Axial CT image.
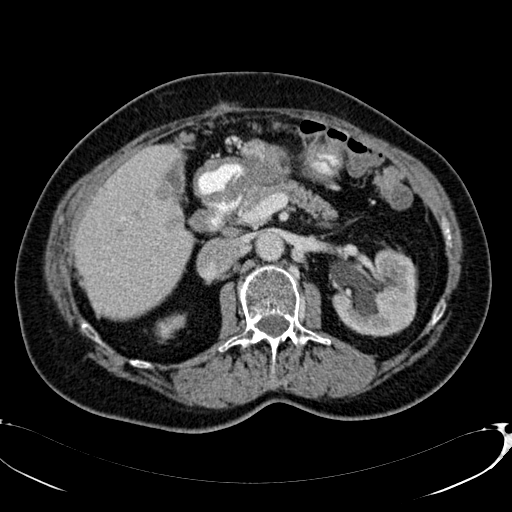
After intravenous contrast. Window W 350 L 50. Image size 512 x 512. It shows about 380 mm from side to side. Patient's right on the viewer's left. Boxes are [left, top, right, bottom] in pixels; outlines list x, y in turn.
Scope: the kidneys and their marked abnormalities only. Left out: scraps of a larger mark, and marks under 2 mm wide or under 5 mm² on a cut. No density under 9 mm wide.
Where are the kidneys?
Right kidney tissue: [157, 313, 187, 341]. The left renal parenchyma is at [331, 248, 419, 337]; the slice crosses its interpolar region.
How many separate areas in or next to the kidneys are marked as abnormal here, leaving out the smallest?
None.
No lesion is recorded in either kidney on this cut.